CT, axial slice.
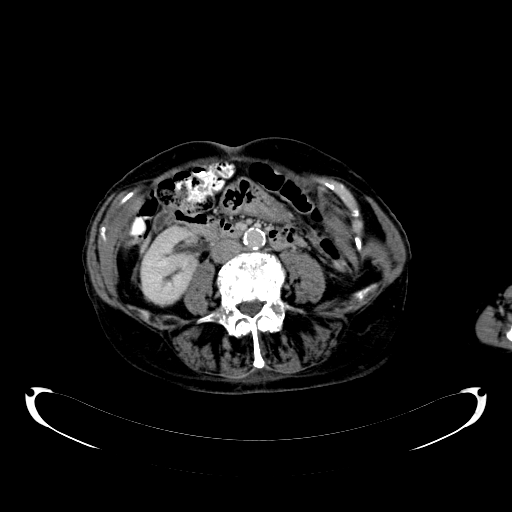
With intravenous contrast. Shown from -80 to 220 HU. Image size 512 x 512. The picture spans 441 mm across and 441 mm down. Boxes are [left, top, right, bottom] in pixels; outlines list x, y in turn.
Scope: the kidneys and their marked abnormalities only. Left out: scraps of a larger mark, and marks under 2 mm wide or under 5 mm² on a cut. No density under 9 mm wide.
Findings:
Right kidney tissue: outline [171, 226, 188, 228, 195, 232, 196, 236, 192, 237, 189, 240, 189, 242, 187, 237, 181, 241, 174, 248, 172, 252, 176, 254, 192, 255, 197, 260, 197, 266, 187, 289, 180, 299, 171, 305, 160, 306, 151, 302, 144, 296, 141, 287, 141, 264, 152, 242, 161, 232]. This cut lies at the very end of the left kidney.
No focal abnormality is marked in the right kidney on this image.